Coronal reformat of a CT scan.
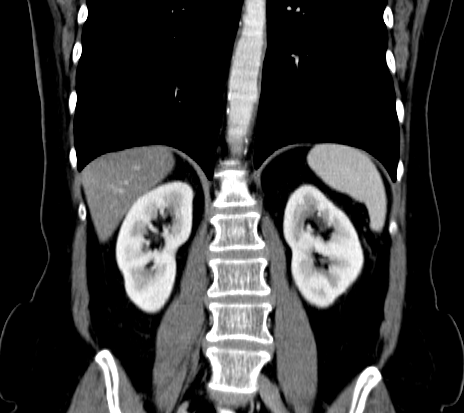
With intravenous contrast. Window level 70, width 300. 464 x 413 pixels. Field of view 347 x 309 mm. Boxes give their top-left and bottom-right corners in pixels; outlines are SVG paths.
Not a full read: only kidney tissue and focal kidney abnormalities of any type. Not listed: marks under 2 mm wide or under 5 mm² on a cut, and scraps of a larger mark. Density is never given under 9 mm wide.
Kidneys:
Right kidney tissue: x1=113 y1=178 x2=195 y2=316. Left kidney x1=282 y1=182 x2=366 y2=310.
No focal abnormality is marked in either kidney on this image.